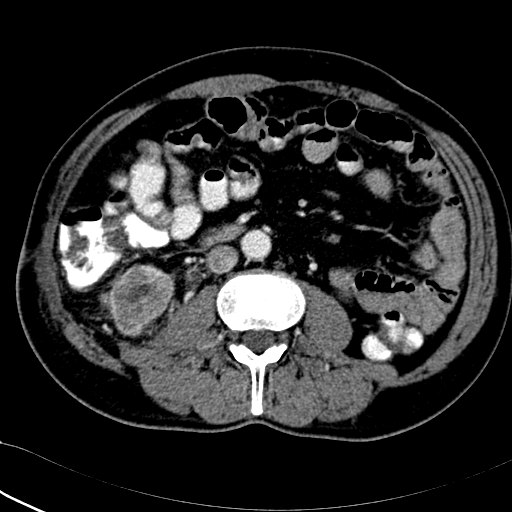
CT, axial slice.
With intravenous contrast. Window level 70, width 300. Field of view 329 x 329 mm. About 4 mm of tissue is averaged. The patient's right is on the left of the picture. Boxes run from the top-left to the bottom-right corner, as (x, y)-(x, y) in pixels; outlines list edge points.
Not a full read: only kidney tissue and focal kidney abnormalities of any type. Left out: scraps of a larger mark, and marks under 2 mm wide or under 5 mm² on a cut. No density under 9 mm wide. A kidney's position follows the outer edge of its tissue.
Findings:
No right kidney tissue is outlined on this cut, only the focal lesion. No left kidney on this image.
Focal lesion of the right kidney, 47 x 37 mm, outline (134, 266) (150, 267) (156, 270) (157, 272) (166, 274) (171, 279) (172, 295) (168, 306) (160, 315) (157, 316) (153, 321) (148, 323) (147, 326) (136, 335) (130, 335) (124, 334) (119, 330) (111, 310) (105, 303) (102, 302) (102, 296) (110, 292) (110, 288) (115, 283) (114, 280) (117, 279) (119, 276) (122, 276) (124, 273) (127, 272) (127, 270); attenuation near 65 HU.